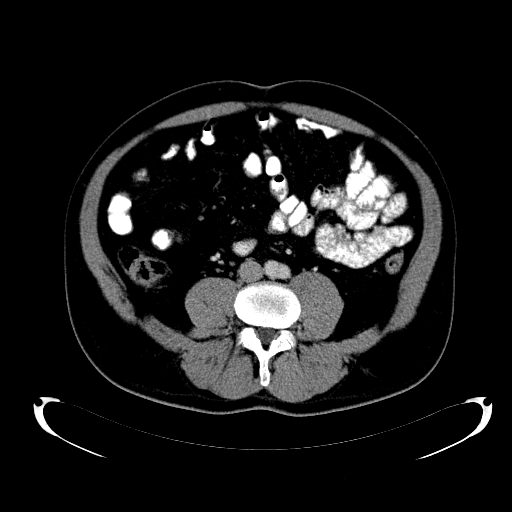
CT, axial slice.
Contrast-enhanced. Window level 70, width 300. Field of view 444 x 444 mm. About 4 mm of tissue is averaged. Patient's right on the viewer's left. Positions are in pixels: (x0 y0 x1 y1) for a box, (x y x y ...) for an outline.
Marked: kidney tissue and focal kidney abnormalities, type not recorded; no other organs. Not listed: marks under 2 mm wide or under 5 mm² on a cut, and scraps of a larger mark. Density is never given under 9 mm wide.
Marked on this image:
The slice lies below the level of the kidneys, by less than 3 cm; no kidney tissue is cut.